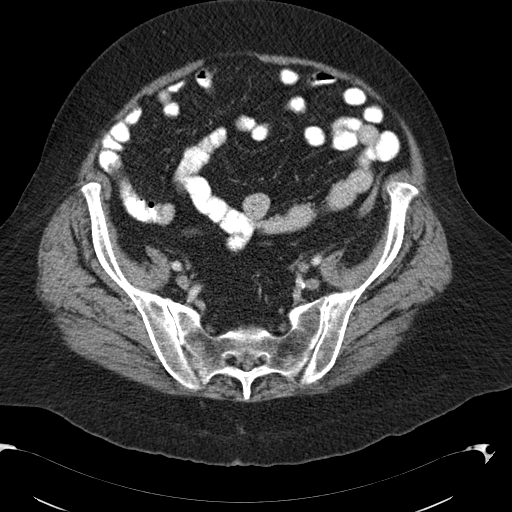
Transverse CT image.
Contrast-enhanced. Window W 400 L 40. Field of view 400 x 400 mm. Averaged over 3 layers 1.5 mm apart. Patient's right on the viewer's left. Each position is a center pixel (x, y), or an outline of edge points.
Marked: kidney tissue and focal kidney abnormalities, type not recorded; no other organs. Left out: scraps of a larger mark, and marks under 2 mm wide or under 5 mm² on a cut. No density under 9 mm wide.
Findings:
The slice lies below the level of the kidneys, by roughly 9 cm; no kidney tissue is cut.